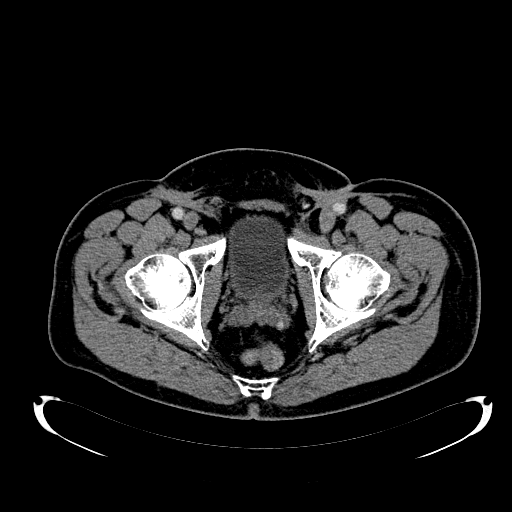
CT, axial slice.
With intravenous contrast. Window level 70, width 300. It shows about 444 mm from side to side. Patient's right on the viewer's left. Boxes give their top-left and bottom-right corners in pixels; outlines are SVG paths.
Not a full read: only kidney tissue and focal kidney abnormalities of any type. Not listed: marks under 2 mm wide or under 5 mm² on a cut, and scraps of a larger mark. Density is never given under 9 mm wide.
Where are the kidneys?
The slice lies below the level of the kidneys, by roughly 17 cm; no kidney tissue is cut.
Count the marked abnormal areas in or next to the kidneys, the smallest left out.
None.